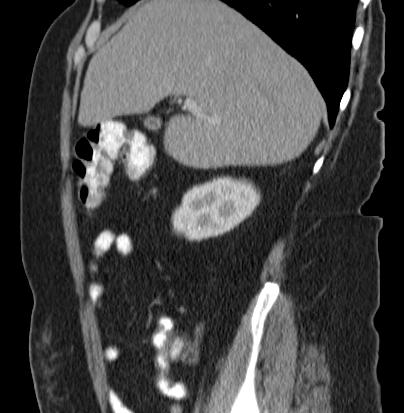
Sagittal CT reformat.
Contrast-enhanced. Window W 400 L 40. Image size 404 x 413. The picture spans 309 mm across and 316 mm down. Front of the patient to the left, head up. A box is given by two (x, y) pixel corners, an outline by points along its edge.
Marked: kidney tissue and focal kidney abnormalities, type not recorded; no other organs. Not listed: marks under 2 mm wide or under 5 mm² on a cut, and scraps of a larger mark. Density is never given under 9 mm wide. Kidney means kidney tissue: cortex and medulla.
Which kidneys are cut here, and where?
The right renal parenchyma is at (170, 176)-(261, 243).
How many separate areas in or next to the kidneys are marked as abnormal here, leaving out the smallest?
None.
The right kidney shows no marked abnormality here.